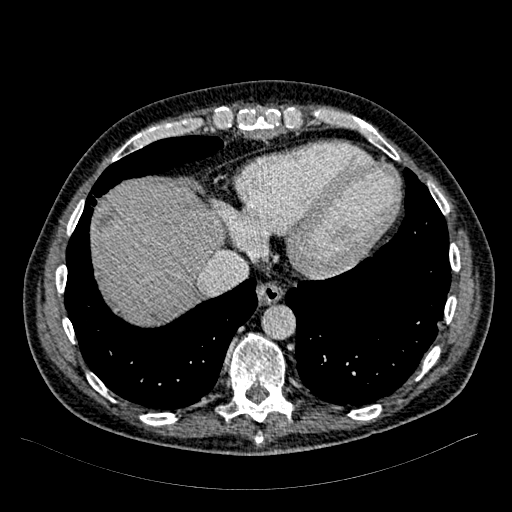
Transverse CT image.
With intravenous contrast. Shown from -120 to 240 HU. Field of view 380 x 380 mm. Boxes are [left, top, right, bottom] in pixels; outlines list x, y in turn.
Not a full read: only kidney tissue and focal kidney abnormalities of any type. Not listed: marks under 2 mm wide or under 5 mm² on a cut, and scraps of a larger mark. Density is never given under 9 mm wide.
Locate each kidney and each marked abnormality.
No kidney is on this slice, which lies roughly 6 cm above the level of the kidneys.